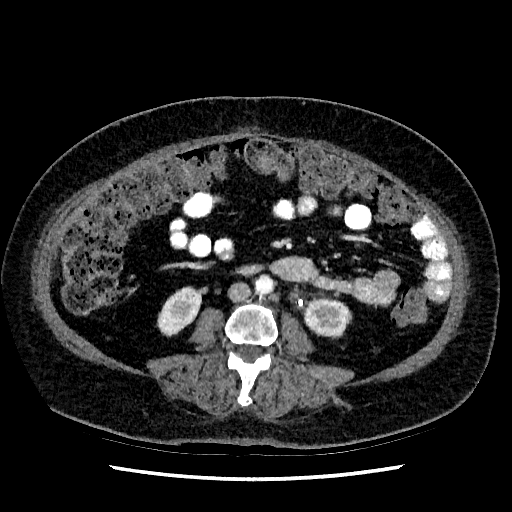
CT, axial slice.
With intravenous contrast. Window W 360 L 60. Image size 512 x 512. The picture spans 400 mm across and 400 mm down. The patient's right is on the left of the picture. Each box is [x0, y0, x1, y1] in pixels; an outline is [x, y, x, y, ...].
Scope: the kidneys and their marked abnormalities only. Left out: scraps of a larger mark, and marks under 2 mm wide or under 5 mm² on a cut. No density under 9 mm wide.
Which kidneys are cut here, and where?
Right kidney [157, 285, 204, 337], cut through its lower pole. Left kidney [301, 298, 354, 340]; the slice crosses its lower pole.
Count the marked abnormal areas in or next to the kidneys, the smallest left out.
None.
No focal abnormality is marked in either kidney on this image.